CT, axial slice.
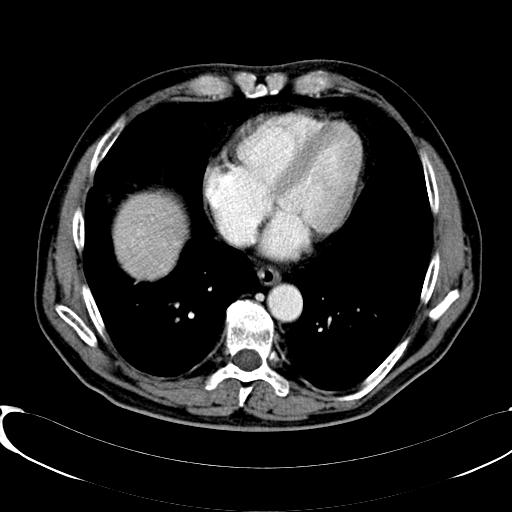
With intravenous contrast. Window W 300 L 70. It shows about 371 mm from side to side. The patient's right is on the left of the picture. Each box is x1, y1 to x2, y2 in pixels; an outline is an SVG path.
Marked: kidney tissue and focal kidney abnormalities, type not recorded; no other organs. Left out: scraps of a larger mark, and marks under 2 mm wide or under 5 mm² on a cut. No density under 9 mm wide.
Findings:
No kidney is on this slice, which lies about 9 cm above the level of the kidneys.